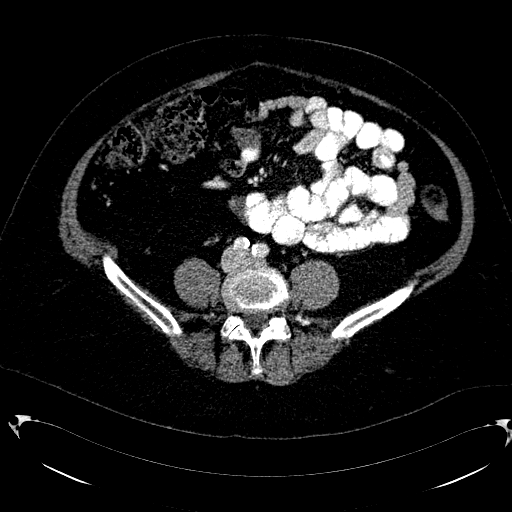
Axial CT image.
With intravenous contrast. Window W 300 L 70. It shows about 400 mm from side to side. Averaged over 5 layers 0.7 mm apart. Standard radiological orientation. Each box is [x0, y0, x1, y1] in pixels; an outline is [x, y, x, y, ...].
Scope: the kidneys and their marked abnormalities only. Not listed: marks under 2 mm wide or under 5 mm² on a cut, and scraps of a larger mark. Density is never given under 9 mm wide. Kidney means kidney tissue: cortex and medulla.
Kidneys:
No kidney is on this slice, which lies less than 3 cm below the level of the kidneys.